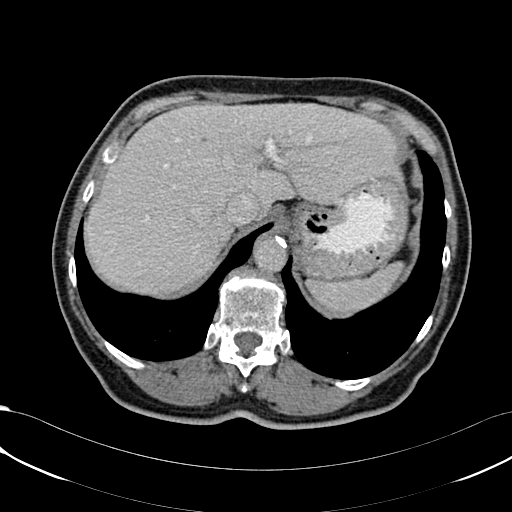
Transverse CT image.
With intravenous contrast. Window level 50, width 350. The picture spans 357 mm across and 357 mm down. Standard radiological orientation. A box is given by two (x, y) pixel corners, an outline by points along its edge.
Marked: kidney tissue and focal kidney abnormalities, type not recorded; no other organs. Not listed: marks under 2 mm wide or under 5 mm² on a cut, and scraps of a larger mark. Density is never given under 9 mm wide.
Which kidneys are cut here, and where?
This slice is roughly 4 cm above the level of the kidneys and shows no kidney.
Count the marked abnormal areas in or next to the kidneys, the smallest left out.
None.